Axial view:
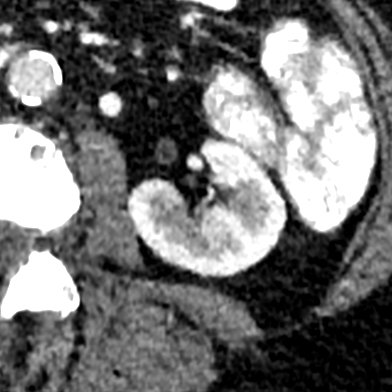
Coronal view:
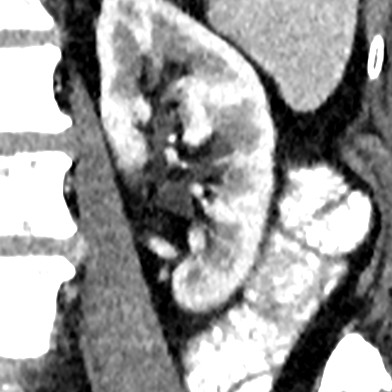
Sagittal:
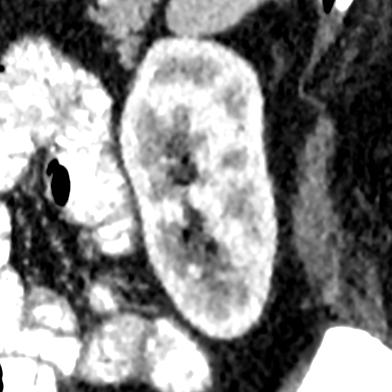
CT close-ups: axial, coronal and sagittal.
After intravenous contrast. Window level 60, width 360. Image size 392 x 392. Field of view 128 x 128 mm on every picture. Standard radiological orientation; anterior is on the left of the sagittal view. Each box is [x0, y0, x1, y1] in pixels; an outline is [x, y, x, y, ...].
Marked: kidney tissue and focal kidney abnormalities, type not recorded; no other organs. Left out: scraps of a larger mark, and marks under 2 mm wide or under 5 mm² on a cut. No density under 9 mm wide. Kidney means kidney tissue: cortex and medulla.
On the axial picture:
Left kidney tissue: outline [214, 141, 228, 142, 253, 158, 261, 166, 274, 184, 279, 195, 285, 201, 285, 224, 281, 228, 270, 250, 257, 262, 246, 267, 245, 271, 238, 274, 229, 274, 227, 276, 205, 276, 203, 274, 196, 274, 188, 269, 180, 268, 176, 264, 160, 257, 140, 237, 130, 210, 130, 194, 136, 188, 149, 181, 164, 181, 169, 183, 174, 189, 184, 210, 198, 218, 208, 217, 222, 201, 228, 199, 214, 171, 206, 163, 201, 154, 201, 149, 205, 144].
No focal abnormality is marked in the left kidney on this image.
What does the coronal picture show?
Left kidney tissue: outline [103, 0, 169, 1, 233, 46, 258, 76, 268, 106, 269, 117, 274, 125, 271, 200, 268, 215, 263, 226, 263, 233, 252, 262, 241, 281, 223, 300, 213, 306, 197, 309, 179, 303, 173, 287, 172, 277, 194, 253, 204, 251, 211, 245, 216, 218, 213, 194, 221, 179, 221, 176, 213, 163, 218, 156, 219, 148, 216, 144, 204, 144, 192, 148, 187, 145, 183, 138, 174, 101, 174, 82, 187, 71, 186, 65, 183, 63, 169, 63, 158, 67, 148, 66, 140, 75, 142, 98, 134, 125, 134, 129, 145, 142, 145, 148, 136, 171, 128, 172, 117, 164, 116, 151, 109, 138, 106, 123, 101, 115, 101, 96, 99, 91, 101, 70, 99, 67, 96, 26].
No focal abnormality is marked in the left kidney on this image.
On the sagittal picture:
Left kidney tissue: outline [168, 38, 210, 41, 230, 49, 244, 60, 256, 74, 260, 87, 261, 101, 264, 109, 263, 143, 267, 163, 267, 181, 272, 187, 276, 212, 276, 251, 271, 283, 267, 290, 266, 300, 259, 312, 257, 322, 242, 337, 232, 340, 216, 339, 197, 330, 183, 315, 161, 281, 146, 248, 139, 198, 131, 175, 126, 169, 120, 146, 121, 123, 133, 91, 137, 73, 149, 50, 160, 41].
No focal lesion is recorded in the left kidney on this cut.